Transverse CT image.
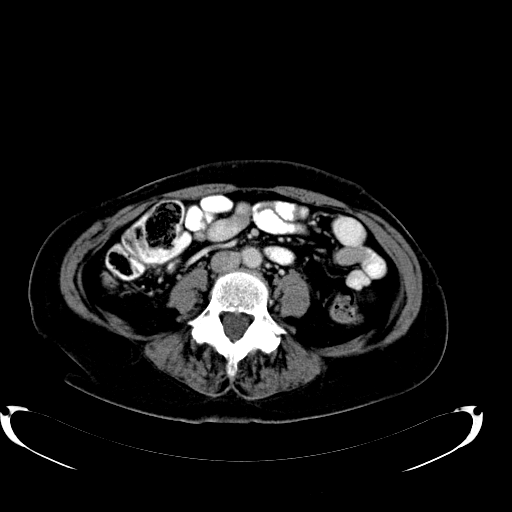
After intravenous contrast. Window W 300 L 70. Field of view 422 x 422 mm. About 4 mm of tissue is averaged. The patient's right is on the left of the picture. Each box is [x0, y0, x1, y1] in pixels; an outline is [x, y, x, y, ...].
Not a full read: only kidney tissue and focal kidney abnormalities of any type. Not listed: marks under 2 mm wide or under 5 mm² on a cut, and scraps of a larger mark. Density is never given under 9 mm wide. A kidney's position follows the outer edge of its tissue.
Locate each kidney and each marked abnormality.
No kidney is on this slice, which lies about 3 cm below the level of the kidneys.